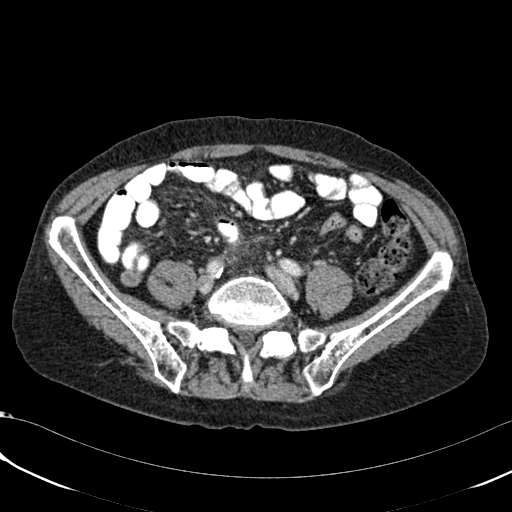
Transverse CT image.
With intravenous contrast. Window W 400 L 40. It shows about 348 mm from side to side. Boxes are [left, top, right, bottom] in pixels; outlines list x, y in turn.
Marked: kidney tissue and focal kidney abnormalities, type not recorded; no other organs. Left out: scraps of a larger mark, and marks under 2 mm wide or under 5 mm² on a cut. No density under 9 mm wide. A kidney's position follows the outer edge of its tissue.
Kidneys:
The slice lies below the level of the kidneys, by about 4 cm; no kidney tissue is cut.